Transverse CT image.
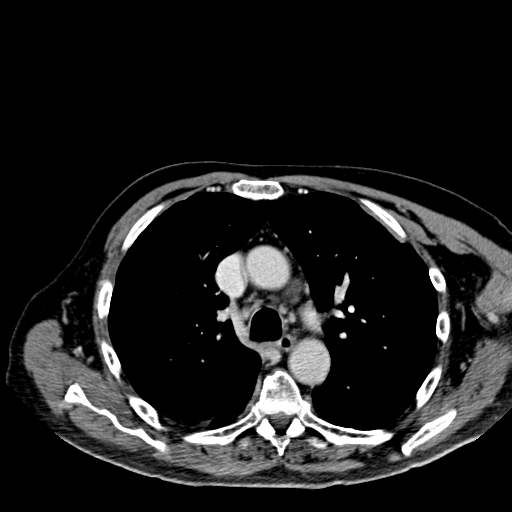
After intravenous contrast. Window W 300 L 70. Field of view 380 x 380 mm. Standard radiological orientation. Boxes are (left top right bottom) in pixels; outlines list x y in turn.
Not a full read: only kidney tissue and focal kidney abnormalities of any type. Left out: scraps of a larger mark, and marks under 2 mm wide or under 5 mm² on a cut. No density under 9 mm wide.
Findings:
No kidney is on this slice, which lies roughly 18 cm above the level of the kidney.